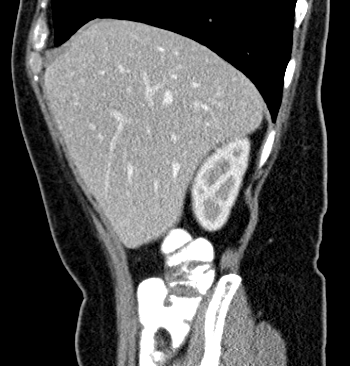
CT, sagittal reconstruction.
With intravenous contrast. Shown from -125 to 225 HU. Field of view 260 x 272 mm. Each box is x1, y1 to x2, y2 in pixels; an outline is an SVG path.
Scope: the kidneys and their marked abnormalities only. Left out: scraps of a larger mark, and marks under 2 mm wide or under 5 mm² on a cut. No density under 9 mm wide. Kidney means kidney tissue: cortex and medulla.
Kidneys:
Right kidney x1=190 y1=138 x2=253 y2=233.
The right kidney shows no marked focal abnormality here.